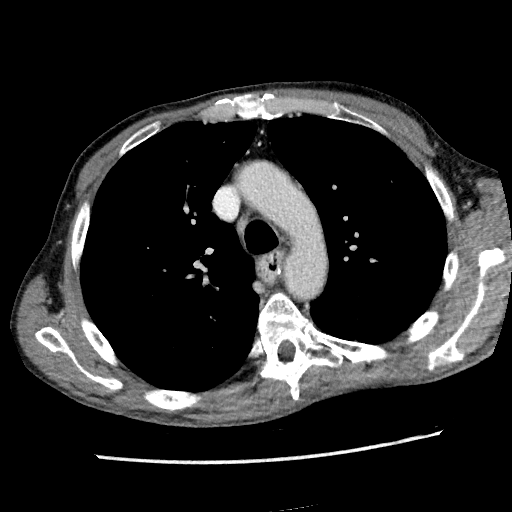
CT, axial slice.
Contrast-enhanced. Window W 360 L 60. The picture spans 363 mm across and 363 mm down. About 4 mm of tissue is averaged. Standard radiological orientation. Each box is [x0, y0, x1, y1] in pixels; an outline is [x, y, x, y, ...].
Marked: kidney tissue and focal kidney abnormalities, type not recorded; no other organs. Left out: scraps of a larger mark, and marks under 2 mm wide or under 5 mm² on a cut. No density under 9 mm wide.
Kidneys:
No kidney is on this slice, which lies roughly 14 cm above the level of the kidneys.